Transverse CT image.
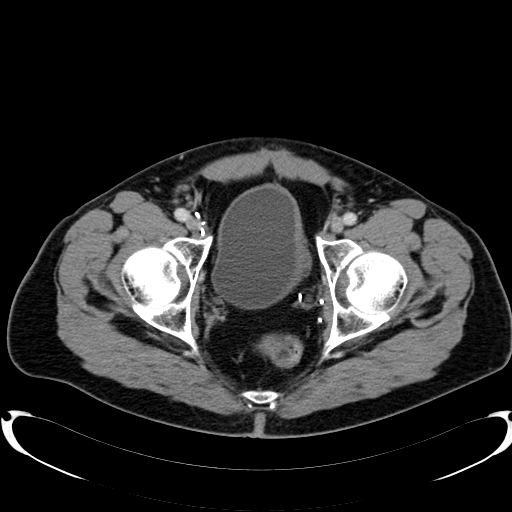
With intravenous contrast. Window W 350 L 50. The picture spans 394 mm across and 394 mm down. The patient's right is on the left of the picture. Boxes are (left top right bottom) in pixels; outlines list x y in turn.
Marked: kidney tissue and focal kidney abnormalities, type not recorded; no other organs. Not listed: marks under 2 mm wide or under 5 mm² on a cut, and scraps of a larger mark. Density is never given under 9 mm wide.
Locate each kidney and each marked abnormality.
This slice is roughly 16 cm below the level of the kidneys and shows no kidney.